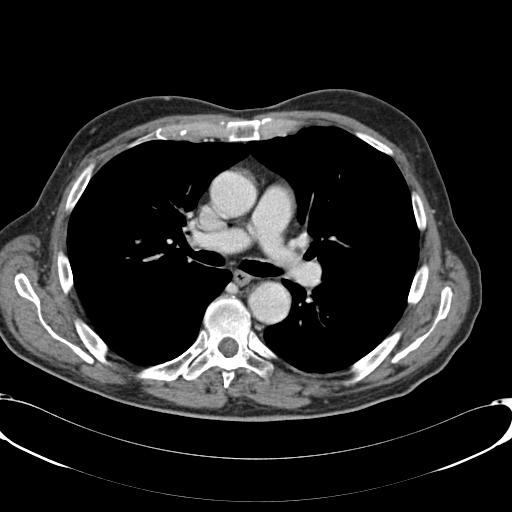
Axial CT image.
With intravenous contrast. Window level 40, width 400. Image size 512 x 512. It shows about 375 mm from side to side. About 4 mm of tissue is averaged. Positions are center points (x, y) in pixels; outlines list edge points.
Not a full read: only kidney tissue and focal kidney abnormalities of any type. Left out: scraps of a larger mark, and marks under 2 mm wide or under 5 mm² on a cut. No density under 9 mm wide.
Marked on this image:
This slice is about 16 cm above the level of the kidneys and shows no kidney.